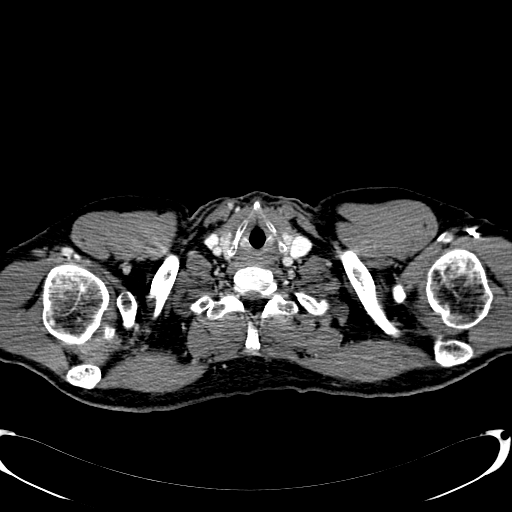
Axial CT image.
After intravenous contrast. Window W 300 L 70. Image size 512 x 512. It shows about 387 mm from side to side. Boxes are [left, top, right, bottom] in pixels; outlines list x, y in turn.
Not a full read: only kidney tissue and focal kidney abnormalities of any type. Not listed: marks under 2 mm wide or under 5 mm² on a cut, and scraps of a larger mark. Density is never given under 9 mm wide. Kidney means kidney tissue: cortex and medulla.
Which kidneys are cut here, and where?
No kidney is on this slice, which lies about 26 cm above the level of the kidney.
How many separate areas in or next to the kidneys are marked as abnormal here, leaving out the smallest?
None.